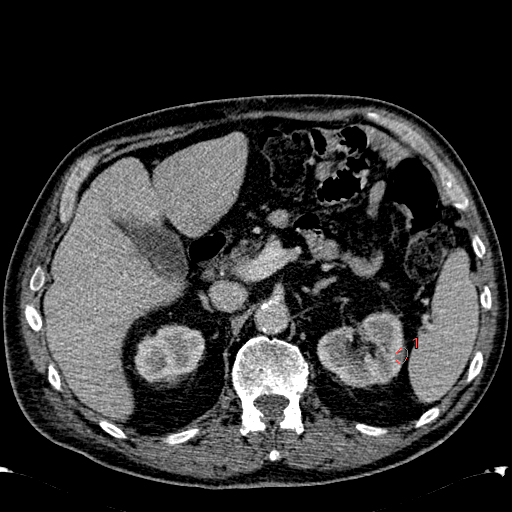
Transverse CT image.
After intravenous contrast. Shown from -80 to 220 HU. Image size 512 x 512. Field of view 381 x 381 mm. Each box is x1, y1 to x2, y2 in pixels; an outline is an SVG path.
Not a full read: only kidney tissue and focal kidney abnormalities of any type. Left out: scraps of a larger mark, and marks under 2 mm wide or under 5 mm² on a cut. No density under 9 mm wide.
The right renal parenchyma is at x1=133 y1=323 x2=207 y2=384; the slice crosses its upper pole. Left kidney x1=315 y1=309 x2=406 y2=389; the slice crosses its upper pole.
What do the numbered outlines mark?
1. 10 mm lesion of the left kidney, lateral part.